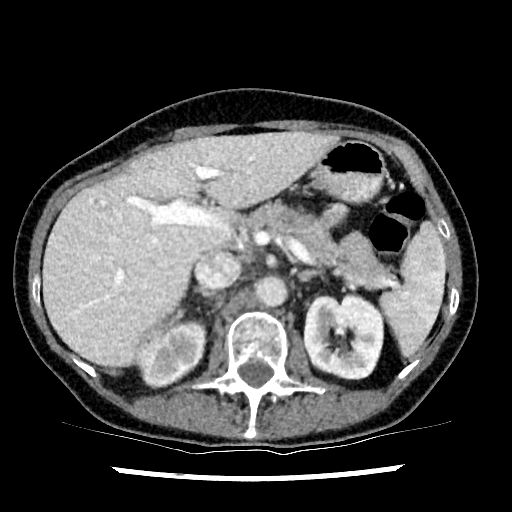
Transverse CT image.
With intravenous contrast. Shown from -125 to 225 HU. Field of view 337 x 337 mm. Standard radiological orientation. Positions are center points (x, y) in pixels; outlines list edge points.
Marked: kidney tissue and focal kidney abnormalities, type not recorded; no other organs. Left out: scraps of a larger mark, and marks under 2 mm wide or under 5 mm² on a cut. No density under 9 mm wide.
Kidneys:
Right kidney tissue: outline (187, 324) (198, 324) (205, 328) (205, 333) (207, 336) (205, 337) (204, 356) (202, 357) (201, 362) (198, 364) (198, 366) (195, 366) (190, 372) (188, 372) (184, 377) (180, 378) (178, 381) (176, 381) (173, 384) (170, 384) (169, 386) (153, 387) (144, 383) (143, 373) (141, 372) (140, 366) (138, 365) (138, 357) (140, 356) (141, 348) (143, 347) (144, 343) (148, 342) (149, 337) (155, 333) (165, 333) (170, 328), cut through its upper third. Left kidney tissue: outline (346, 296) (359, 296) (360, 298) (365, 299) (377, 308) (378, 312) (383, 318) (384, 339) (380, 359) (378, 360) (377, 366) (375, 367) (372, 374) (369, 377) (363, 378) (362, 380) (348, 380) (347, 378) (337, 377) (336, 375) (330, 374) (329, 372) (321, 371) (317, 366) (314, 365) (313, 361) (311, 360) (304, 341) (304, 329) (305, 324) (307, 323) (308, 311) (310, 310) (311, 304) (318, 298) (330, 297) (333, 298) (340, 305) (342, 303) (343, 299).
No focal abnormality is recorded in either kidney on this cut.